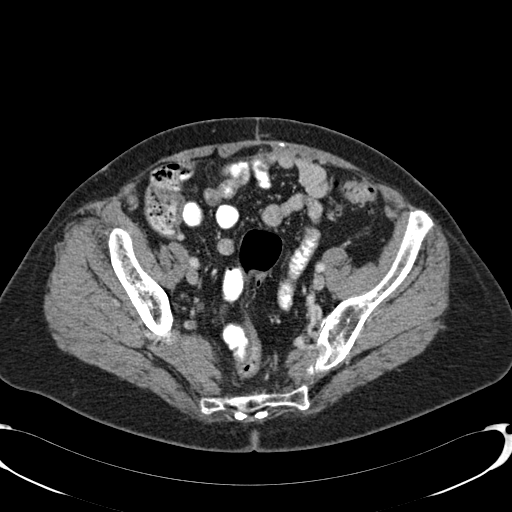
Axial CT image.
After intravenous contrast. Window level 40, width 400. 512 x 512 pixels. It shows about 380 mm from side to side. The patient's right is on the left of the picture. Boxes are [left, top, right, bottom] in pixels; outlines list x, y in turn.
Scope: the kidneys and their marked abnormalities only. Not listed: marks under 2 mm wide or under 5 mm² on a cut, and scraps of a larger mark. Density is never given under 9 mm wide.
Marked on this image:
This slice is roughly 9 cm below the level of the kidneys and shows no kidney.